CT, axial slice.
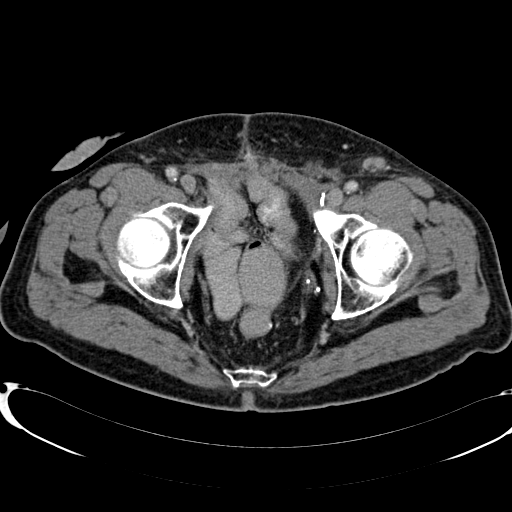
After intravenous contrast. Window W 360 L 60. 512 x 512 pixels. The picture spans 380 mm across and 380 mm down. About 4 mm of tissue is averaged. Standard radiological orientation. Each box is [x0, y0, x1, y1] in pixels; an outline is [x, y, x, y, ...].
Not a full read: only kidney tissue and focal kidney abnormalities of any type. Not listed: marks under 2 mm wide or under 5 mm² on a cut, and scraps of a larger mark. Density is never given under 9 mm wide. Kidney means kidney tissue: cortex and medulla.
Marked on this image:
This slice is roughly 14 cm below the level of the kidney and shows no kidney.